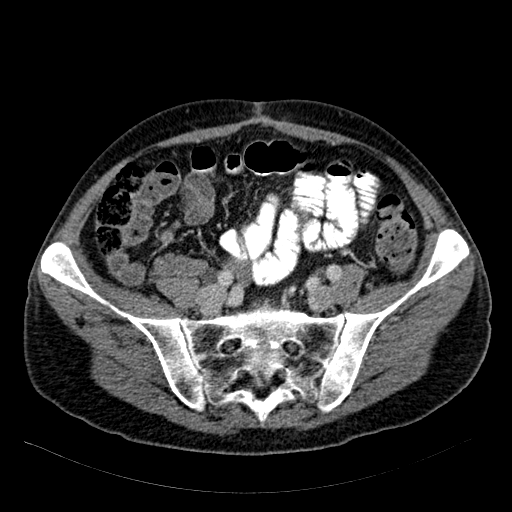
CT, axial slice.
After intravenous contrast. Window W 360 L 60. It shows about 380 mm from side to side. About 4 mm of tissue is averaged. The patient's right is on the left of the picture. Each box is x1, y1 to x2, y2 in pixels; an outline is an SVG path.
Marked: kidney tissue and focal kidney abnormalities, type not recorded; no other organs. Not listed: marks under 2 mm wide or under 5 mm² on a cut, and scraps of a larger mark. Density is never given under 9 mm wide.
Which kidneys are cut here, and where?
The slice lies below the level of the kidneys, by roughly 6 cm; no kidney tissue is cut.
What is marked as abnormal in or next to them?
None.